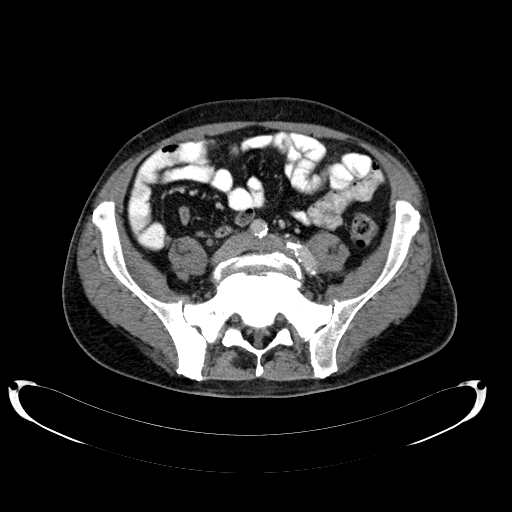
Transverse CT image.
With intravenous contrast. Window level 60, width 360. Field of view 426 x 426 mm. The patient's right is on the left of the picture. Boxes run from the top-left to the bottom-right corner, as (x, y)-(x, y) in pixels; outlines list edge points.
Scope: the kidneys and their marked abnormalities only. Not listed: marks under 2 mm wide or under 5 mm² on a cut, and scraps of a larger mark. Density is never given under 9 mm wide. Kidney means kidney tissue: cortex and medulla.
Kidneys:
This slice is roughly 6 cm below the level of the kidneys and shows no kidney.